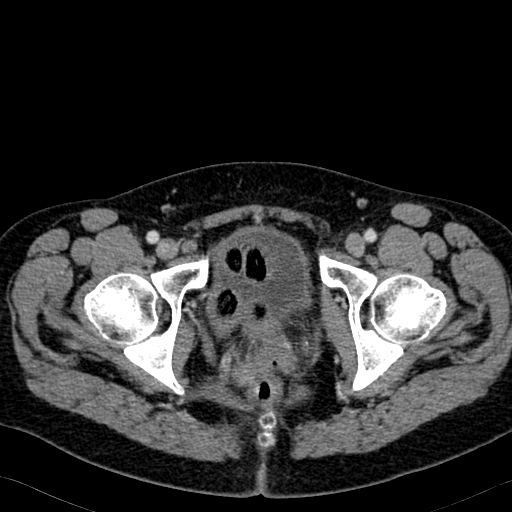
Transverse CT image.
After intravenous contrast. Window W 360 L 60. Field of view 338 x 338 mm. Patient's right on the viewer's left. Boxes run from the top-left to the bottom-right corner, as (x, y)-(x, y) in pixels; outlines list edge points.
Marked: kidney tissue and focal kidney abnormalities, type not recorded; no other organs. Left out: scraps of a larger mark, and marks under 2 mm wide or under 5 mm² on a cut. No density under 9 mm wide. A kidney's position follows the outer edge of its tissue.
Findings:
This slice is about 17 cm below the level of the kidneys and shows no kidney.